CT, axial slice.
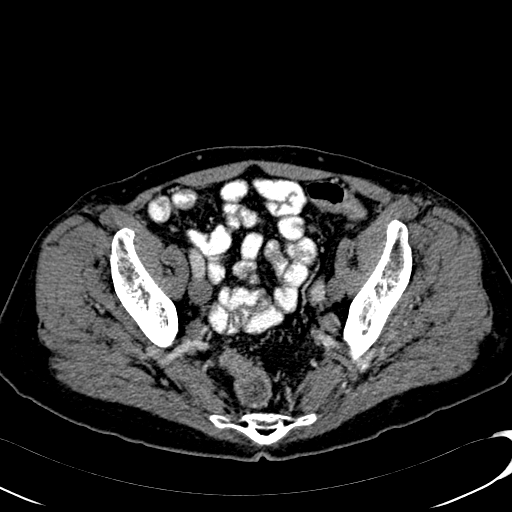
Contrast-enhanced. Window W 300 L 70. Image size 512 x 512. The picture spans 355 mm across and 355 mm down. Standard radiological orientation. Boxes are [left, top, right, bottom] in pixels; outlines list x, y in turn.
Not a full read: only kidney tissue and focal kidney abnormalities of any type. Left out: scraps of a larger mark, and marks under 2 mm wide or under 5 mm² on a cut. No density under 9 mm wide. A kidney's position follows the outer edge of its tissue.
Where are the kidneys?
The slice lies below the level of the kidneys, by roughly 11 cm; no kidney tissue is cut.
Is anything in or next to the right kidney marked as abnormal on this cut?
No.
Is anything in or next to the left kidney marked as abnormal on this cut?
No.